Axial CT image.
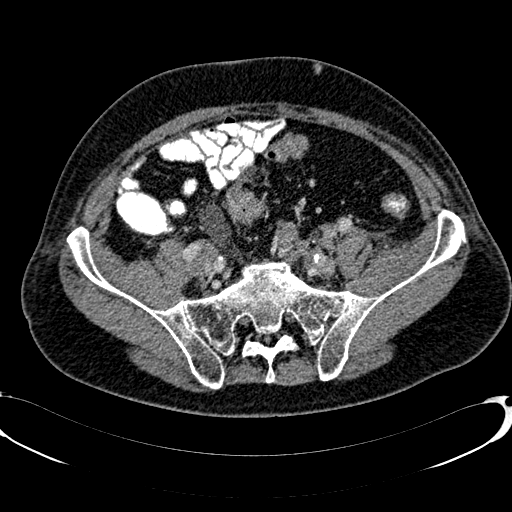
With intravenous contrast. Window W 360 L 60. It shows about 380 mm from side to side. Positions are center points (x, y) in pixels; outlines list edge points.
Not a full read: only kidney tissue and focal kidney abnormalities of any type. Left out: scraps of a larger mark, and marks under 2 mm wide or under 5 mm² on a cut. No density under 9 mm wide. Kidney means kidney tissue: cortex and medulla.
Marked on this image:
No kidney is on this slice, which lies roughly 8 cm below the level of the kidneys.